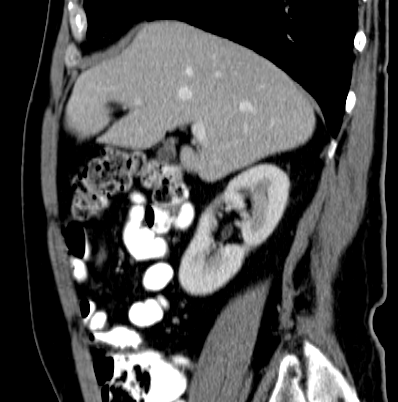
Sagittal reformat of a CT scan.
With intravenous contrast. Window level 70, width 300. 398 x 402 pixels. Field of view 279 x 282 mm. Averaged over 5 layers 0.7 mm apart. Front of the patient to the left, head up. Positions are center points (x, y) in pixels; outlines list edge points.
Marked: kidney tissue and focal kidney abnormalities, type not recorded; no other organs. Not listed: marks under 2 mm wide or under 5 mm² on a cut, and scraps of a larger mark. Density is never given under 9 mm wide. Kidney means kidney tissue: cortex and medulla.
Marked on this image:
Right kidney tissue: outline (264, 162) (270, 162) (276, 165) (281, 171) (283, 171) (289, 180) (289, 197) (278, 225) (265, 242) (247, 251) (240, 269) (224, 286) (208, 295) (190, 295) (184, 290) (180, 283) (179, 268) (184, 253) (196, 234) (202, 214) (206, 208) (210, 206) (224, 192) (228, 184) (236, 176) (243, 171) (251, 169) (256, 165).
The right kidney shows no marked focal abnormality here.